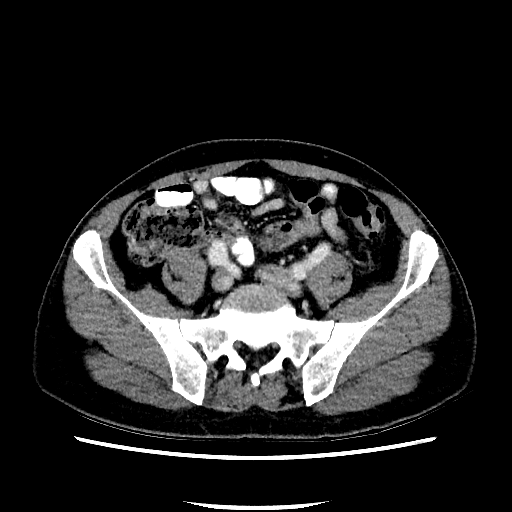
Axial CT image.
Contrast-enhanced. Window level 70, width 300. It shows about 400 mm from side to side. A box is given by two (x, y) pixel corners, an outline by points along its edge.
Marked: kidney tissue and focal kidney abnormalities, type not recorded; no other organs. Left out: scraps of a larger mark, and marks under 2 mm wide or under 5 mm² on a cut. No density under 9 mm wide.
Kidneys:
No kidney is on this slice, which lies roughly 9 cm below the level of the kidneys.